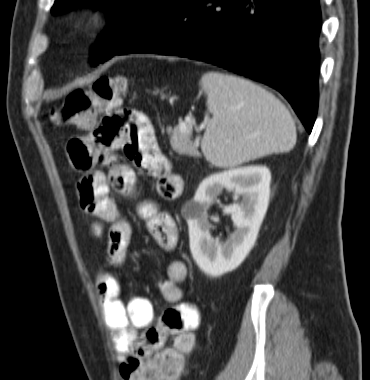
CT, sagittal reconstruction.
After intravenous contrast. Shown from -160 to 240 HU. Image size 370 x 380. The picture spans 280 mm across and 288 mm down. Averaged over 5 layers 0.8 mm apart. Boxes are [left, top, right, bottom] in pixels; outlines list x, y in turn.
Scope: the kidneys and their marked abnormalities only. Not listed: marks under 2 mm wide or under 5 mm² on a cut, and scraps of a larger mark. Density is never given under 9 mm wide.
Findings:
Left kidney tissue: outline [242, 166, 264, 166, 269, 170, 271, 174, 271, 197, 266, 209, 264, 219, 260, 226, 258, 237, 256, 239, 254, 247, 251, 249, 246, 259, 234, 271, 230, 271, 218, 278, 211, 278, 201, 271, 198, 267, 190, 248, 189, 227, 187, 220, 193, 220, 204, 212, 204, 207, 197, 200, 193, 199, 201, 182, 211, 174, 218, 174, 225, 170, 230, 170].
Abnormality of the left kidney, anterior part, 18 x 15 mm, at [180, 199, 206, 221]; attenuation near 15 HU, close to water in density.